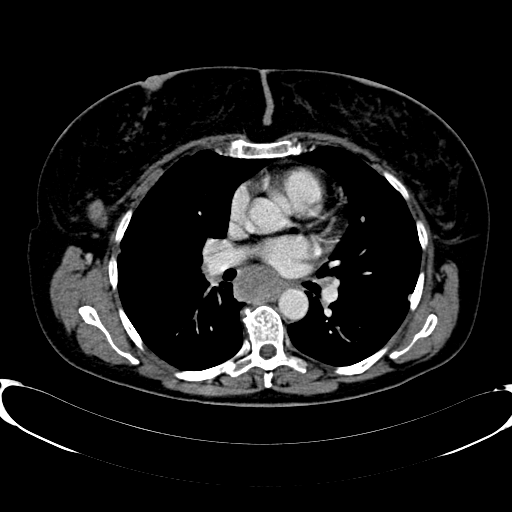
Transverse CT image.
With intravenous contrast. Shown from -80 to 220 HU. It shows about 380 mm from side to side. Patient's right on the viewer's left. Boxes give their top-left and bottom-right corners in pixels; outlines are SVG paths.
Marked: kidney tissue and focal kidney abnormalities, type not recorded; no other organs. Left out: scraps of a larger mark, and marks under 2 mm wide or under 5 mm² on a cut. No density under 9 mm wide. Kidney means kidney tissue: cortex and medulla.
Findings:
The slice lies above the level of the kidneys, by roughly 10 cm; no kidney tissue is cut.